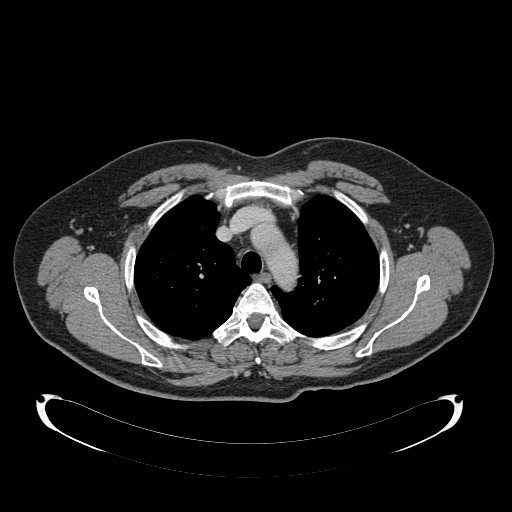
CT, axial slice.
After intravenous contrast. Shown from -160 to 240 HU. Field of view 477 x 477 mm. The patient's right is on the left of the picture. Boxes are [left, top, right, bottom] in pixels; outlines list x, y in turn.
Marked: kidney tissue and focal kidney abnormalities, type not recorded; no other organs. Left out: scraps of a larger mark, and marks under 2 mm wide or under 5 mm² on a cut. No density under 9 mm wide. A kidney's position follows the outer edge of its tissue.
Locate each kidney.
The slice lies above the level of the kidneys, by roughly 20 cm; no kidney tissue is cut.
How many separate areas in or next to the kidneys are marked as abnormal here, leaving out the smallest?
None.